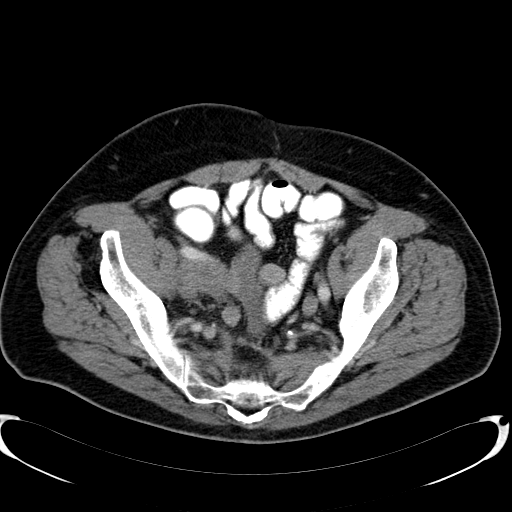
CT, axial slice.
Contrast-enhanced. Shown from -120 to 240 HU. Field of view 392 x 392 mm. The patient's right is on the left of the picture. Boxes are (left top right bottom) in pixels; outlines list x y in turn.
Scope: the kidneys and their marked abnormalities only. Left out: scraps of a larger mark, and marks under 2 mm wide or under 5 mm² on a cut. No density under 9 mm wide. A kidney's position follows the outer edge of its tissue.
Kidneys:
The slice lies below the level of the kidneys, by roughly 9 cm; no kidney tissue is cut.